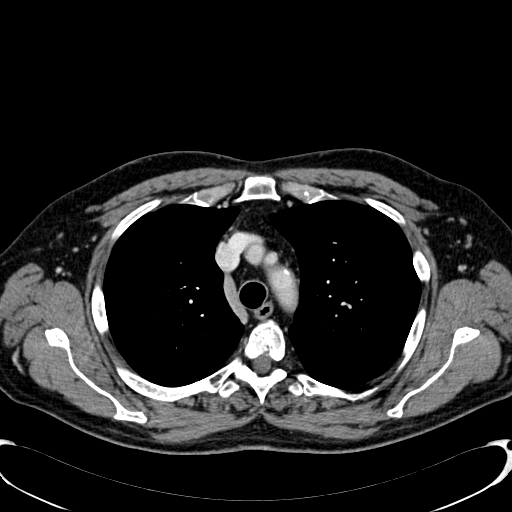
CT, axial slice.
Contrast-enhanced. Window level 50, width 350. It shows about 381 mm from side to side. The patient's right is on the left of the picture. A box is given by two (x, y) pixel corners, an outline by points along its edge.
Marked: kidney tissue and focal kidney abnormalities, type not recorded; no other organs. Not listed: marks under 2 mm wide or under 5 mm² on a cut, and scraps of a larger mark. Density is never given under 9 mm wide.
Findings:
This slice is roughly 23 cm above the level of the kidneys and shows no kidney.